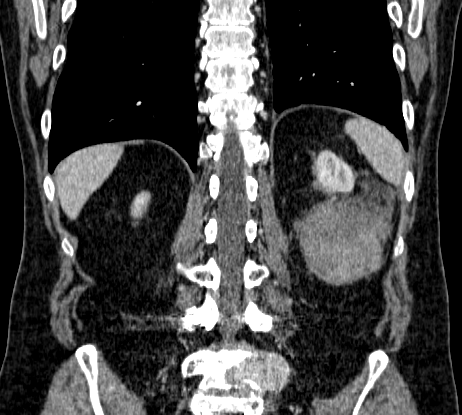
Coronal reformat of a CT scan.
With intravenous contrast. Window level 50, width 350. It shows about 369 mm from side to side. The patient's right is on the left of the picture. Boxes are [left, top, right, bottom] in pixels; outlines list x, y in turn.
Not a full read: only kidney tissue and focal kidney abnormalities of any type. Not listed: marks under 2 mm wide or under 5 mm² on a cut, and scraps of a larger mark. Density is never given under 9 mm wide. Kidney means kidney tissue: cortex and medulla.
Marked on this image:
The right renal parenchyma is at [129, 191, 151, 218]. Left kidney tissue: in two parts, outline [322, 150, 330, 150, 335, 154, 338, 154, 351, 169, 357, 171, 353, 187, 354, 195, 339, 195, 337, 197, 331, 197, 325, 192, 320, 192, 312, 189, 317, 181, 315, 173, 315, 160] and outline [364, 191, 372, 192, 371, 194, 372, 195, 378, 195, 379, 194, 378, 192, 381, 191, 390, 191, 392, 192, 392, 195, 386, 195, 384, 197, 384, 199, 362, 199, 361, 198, 359, 199, 361, 193].
[{"finding": "focal abnormality", "kidney": "left", "size": "89 by 72 mm", "location": "outline [338, 195, 359, 195, 360, 199, 383, 199, 384, 195, 393, 195, 395, 197, 394, 207, 389, 217, 389, 229, 384, 236, 385, 237, 387, 237, 382, 240, 384, 241, 381, 246, 382, 259, 378, 269, 374, 272, 365, 274, 349, 284, 333, 284, 323, 278, 320, 278, 310, 270, 306, 261, 306, 257, 302, 255, 305, 249, 301, 248, 299, 244, 302, 234, 296, 226, 311, 211, 310, 207, 317, 205, 327, 199, 333, 199]"},
{"finding": "focal abnormality", "kidney": "left", "size": "22 by 12 mm", "location": "[362, 179, 392, 193]"}]
The right kidney shows no marked focal abnormality here.